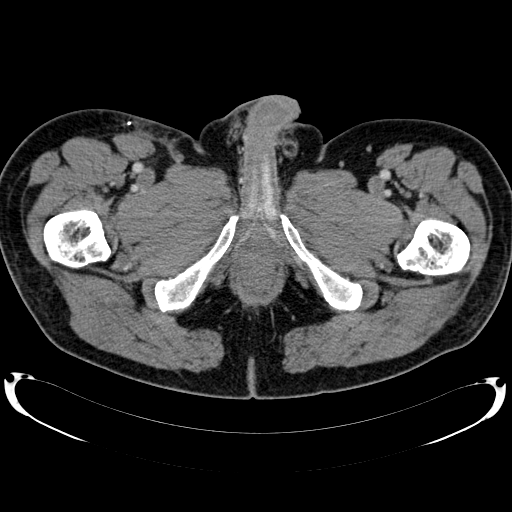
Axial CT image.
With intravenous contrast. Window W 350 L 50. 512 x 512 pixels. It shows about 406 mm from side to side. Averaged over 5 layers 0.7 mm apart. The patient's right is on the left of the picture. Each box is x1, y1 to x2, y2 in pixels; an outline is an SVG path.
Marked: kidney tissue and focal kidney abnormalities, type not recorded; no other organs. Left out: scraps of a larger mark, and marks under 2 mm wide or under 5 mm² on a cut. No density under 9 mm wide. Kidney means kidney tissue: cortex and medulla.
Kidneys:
The slice lies below the level of the kidneys, by about 24 cm; no kidney tissue is cut.